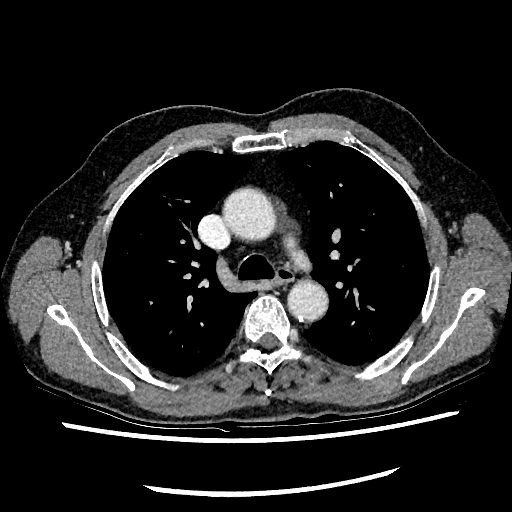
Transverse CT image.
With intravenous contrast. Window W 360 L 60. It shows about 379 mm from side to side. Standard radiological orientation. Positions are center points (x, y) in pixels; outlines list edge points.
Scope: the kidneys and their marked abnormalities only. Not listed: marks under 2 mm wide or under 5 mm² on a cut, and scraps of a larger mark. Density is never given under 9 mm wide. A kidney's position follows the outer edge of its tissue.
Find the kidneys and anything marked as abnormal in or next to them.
The slice lies above the level of the kidneys, by roughly 19 cm; no kidney tissue is cut.